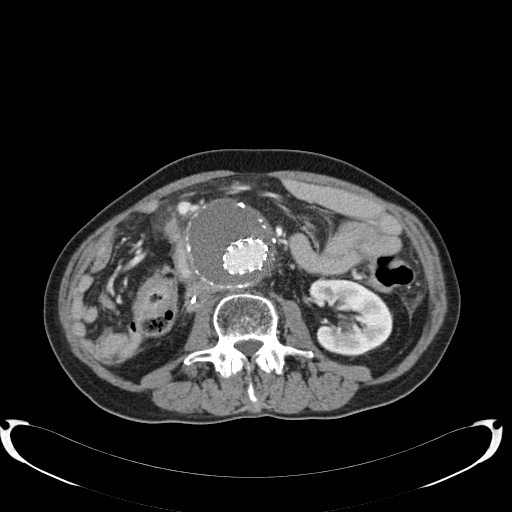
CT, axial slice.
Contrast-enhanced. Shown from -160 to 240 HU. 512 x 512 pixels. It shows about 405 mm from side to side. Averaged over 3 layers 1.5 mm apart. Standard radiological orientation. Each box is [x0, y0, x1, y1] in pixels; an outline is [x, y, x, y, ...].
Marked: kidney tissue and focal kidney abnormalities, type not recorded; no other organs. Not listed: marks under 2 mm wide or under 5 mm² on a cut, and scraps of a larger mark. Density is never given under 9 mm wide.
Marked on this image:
The right renal fossa holds no kidney. Left kidney tissue: outline [320, 279, 326, 279, 327, 281, 344, 280, 358, 283, 361, 286, 367, 288, 371, 292, 381, 297, 382, 300, 386, 303, 392, 316, 392, 331, 388, 339, 378, 348, 370, 350, 367, 353, 360, 355, 339, 354, 325, 349, 317, 339, 317, 331, 321, 326, 334, 326, 337, 329, 340, 327, 344, 331, 348, 330, 351, 324, 357, 325, 360, 329, 361, 329, 363, 327, 359, 321, 359, 313, 356, 311, 349, 310, 348, 304, 344, 301, 320, 301, 314, 299, 311, 296, 310, 291, 312, 284, 319, 281], at the level of its middle third.
No focal lesion is recorded in the left kidney on this cut.